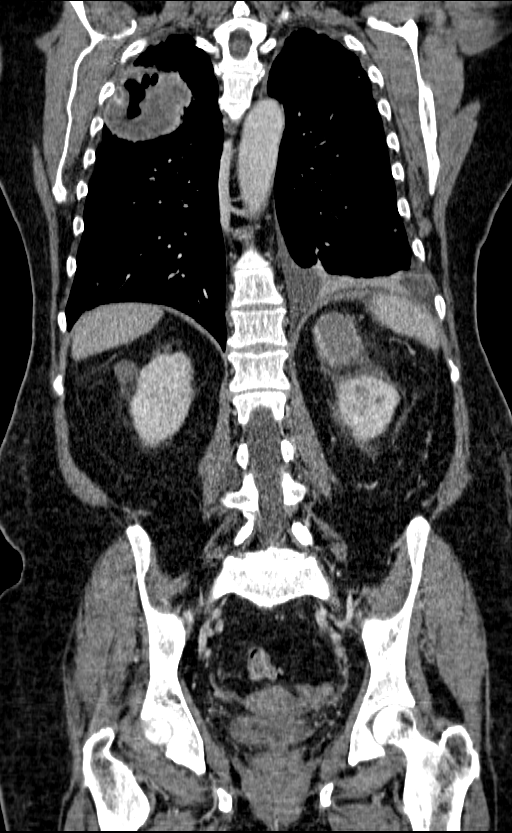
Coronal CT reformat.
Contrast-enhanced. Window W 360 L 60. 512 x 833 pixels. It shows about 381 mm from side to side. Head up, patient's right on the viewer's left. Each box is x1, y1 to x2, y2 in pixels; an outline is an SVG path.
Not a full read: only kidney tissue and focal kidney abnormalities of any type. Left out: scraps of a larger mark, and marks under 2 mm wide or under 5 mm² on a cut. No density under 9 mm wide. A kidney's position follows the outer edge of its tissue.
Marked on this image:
Right kidney tissue: outline M157 353H165L171 357H174L183 353L184 358L191 365L192 397L188 413L179 429L168 439L161 443H145V441L142 439L140 433L134 425L133 417L130 415V402L136 394L137 376L140 373L141 369L147 365Z. Left kidney x1=334 y1=376 x2=401 y2=448.
Focal abnormality of the right kidney, lateral upper pole, 18 x 16 mm, at x1=114 y1=360 x2=139 y2=382; average density 30 HU, lower than the kidney tissue beside it (about 110 HU). 38 x 32 mm mass next to the left kidney, outline M328 314H338L346 318L353 325L358 335V343L345 363H326L318 353L314 340L316 325L319 319Z; more likely arising from the adrenal gland than from the kidney; about 55 HU inside.
Summary: one marked focal abnormality and a mass next to the left kidney.